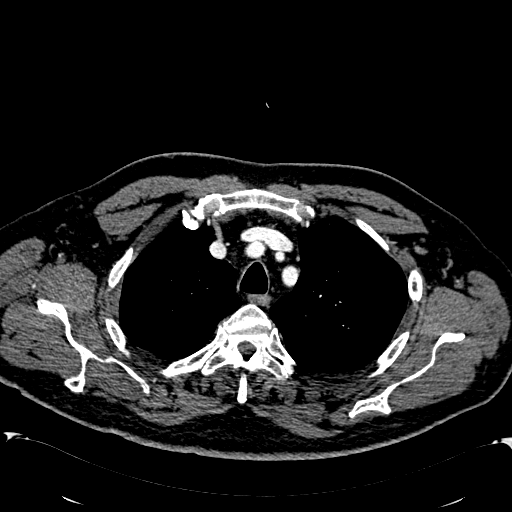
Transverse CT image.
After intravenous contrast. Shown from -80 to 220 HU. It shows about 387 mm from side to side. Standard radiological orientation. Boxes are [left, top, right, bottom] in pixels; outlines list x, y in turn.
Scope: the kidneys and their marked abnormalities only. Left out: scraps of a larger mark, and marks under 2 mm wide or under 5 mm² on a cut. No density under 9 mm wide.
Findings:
This slice is about 21 cm above the level of the kidneys and shows no kidney.